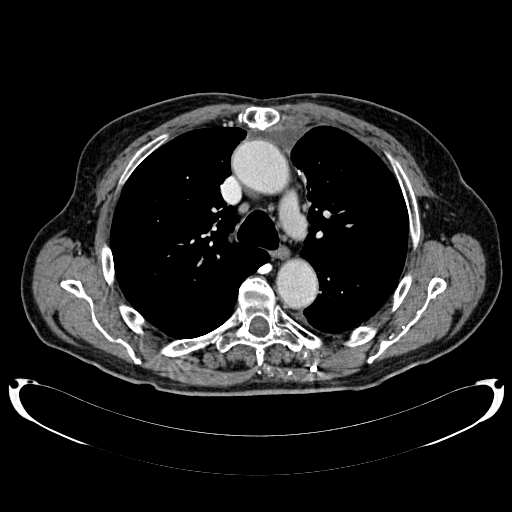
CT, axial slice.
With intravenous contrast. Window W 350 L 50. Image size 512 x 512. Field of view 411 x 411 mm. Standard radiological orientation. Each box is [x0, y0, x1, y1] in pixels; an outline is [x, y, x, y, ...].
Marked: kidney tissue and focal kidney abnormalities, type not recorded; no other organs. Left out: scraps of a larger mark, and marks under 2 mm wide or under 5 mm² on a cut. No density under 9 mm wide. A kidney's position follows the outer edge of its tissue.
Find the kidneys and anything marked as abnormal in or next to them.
This slice is roughly 18 cm above the level of the kidneys and shows no kidney.